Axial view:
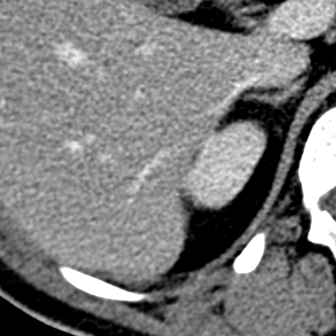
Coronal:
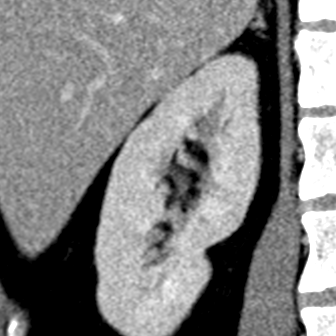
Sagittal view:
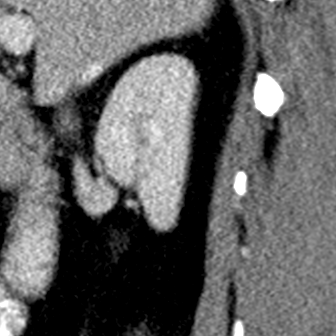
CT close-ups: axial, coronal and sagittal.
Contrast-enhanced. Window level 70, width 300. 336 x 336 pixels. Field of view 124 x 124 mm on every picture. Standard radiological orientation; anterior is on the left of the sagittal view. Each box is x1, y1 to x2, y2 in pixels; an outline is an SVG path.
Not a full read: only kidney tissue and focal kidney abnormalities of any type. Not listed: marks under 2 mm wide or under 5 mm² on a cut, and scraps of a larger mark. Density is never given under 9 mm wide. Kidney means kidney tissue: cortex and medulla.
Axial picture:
Right kidney tissue: outline M238 123L254 125L257 130L264 133V144L260 158L256 161L254 168L246 179L244 185L241 186L239 191L232 195L230 199L222 202H204L202 200H198L193 195L191 185L189 183V172L193 166V162L203 151L208 139L213 137L216 133L225 131L231 125Z, cut through its upper third.
No focal abnormality is marked in the right kidney on this image.
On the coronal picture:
Right kidney tissue: outline M232 52L244 56L254 67L256 74V121L259 140V162L254 187L240 220L219 245L208 249L207 254L209 257V275L205 287L191 310L176 327L174 332L169 335H126L110 321L102 316L101 310L97 304L99 276L95 262V237L105 205L107 186L114 164L140 125L178 86L216 60Z.
The right kidney shows no marked abnormality here.
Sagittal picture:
Right kidney tissue: outline M162 52H170L177 55L191 68L195 77V96L188 135V159L179 207L175 218L171 223L167 225H156L147 218L136 187L131 183L122 182L106 174V162L104 155L97 147L96 131L109 97L125 73L135 67L142 60Z.
The right kidney shows no marked abnormality here.